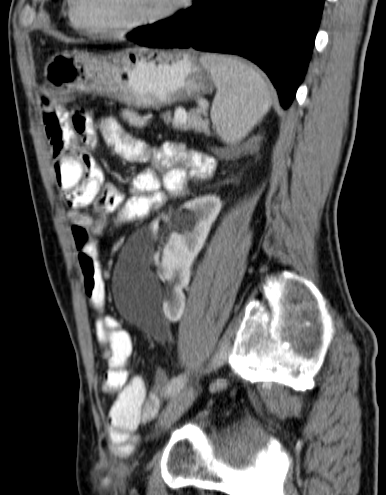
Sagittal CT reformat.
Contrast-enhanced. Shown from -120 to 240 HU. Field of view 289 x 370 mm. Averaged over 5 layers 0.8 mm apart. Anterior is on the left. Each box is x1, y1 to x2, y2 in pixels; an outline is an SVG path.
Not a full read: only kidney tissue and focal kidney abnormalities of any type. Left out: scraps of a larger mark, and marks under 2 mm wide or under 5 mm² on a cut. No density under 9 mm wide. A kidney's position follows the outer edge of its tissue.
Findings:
Left kidney x1=160 y1=193 x2=223 y2=325.
No lesion is recorded in the left kidney on this cut.